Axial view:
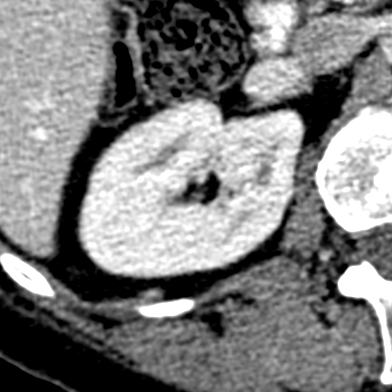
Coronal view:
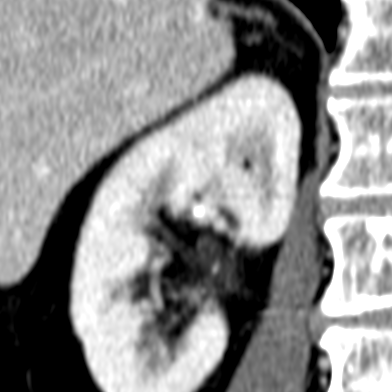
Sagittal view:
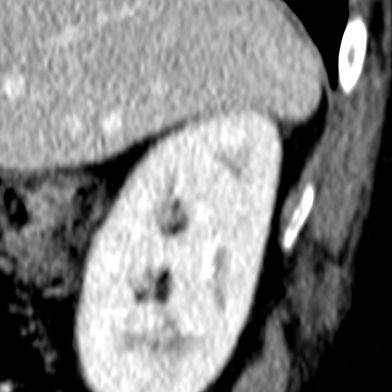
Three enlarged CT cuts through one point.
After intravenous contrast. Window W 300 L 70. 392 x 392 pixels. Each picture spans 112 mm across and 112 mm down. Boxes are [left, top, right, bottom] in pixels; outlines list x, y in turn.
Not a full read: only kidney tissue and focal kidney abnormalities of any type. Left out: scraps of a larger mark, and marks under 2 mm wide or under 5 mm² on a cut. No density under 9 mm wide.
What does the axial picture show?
The right renal parenchyma is at [76, 97, 309, 281].
The right kidney shows no marked abnormality here.
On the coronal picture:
Right kidney [66, 70, 305, 391].
The right kidney shows no marked abnormality here.
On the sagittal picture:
Right kidney tissue: [72, 107, 286, 391].
No abnormality is recorded in the right kidney on this cut.